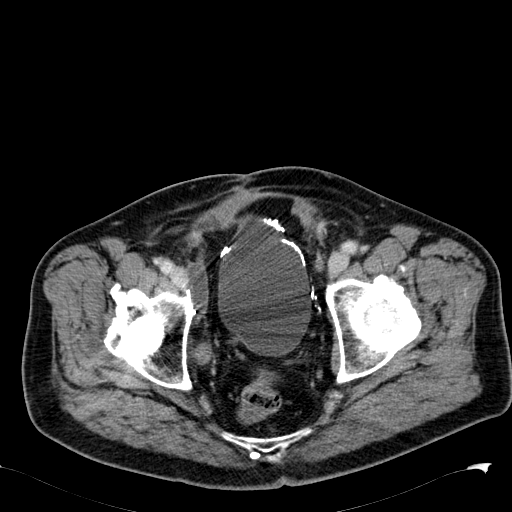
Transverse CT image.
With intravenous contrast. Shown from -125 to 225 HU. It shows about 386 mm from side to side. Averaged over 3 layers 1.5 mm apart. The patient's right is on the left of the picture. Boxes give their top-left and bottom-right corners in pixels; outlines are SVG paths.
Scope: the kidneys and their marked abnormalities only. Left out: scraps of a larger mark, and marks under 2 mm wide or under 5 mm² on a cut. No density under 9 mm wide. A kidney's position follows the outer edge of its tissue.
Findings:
This slice is about 12 cm below the level of the kidney and shows no kidney.